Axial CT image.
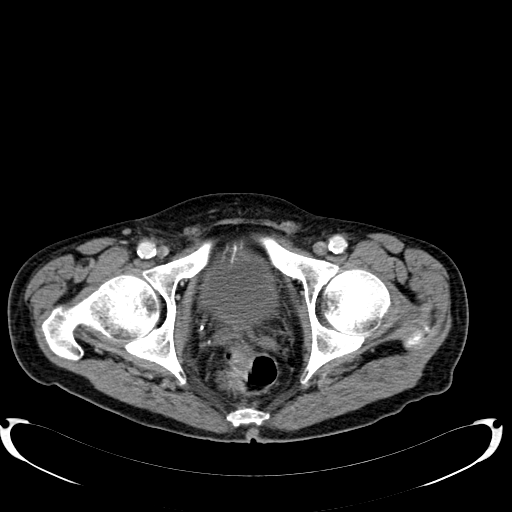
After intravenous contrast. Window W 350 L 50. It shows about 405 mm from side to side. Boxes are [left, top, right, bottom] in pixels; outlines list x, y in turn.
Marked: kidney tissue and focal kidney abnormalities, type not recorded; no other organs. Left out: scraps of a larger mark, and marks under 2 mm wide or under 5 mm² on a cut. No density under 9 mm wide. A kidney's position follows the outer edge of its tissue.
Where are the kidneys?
No kidney is on this slice, which lies roughly 16 cm below the level of the kidney.
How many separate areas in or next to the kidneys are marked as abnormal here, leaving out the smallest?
None.